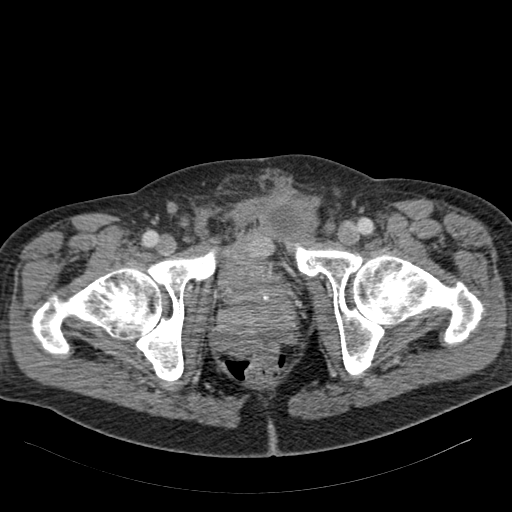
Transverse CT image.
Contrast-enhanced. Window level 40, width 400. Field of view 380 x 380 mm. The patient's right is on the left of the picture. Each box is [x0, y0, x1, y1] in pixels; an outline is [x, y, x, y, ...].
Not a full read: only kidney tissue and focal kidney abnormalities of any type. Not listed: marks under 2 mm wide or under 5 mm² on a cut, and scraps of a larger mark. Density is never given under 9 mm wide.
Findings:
The slice lies below the level of the kidneys, by roughly 18 cm; no kidney tissue is cut.